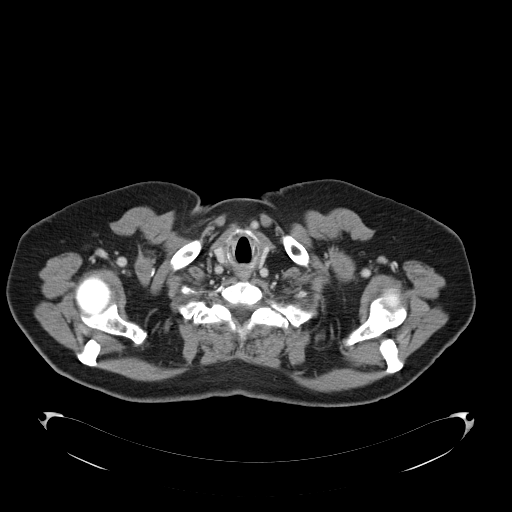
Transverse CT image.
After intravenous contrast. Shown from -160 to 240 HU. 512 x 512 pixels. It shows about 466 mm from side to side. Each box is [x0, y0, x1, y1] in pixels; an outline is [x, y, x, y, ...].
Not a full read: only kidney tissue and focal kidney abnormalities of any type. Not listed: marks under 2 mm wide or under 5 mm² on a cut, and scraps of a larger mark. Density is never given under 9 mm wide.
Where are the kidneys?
No kidney is on this slice, which lies roughly 30 cm above the level of the kidneys.
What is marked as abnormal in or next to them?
None.